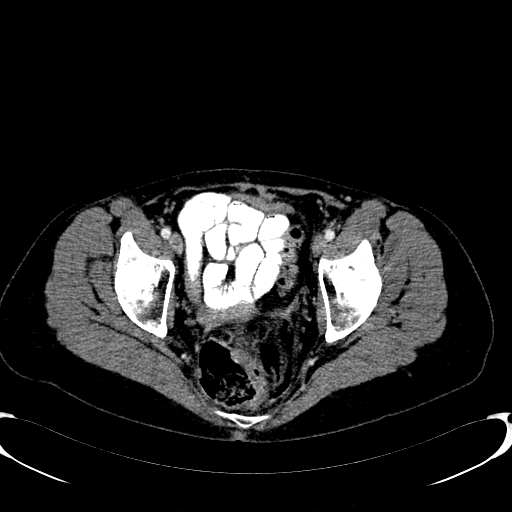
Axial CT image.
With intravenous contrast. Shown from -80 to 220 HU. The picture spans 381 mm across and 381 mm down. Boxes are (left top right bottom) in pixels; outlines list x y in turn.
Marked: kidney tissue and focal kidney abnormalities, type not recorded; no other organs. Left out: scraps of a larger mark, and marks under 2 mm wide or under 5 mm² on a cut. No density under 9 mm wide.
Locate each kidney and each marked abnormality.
The slice lies below the level of the kidneys, by about 15 cm; no kidney tissue is cut.